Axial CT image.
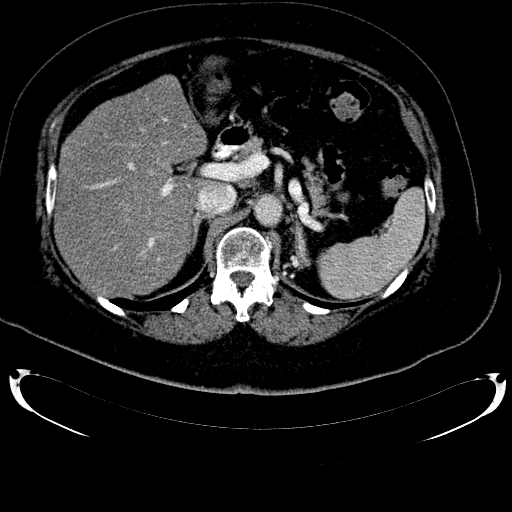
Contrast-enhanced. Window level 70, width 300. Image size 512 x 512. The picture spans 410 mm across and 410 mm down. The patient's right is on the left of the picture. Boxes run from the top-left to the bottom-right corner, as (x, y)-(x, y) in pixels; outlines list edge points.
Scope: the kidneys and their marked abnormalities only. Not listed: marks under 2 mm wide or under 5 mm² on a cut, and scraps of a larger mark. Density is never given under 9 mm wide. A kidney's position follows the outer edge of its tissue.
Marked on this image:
The slice lies above the level of the kidney, by less than 3 cm; no kidney tissue is cut.